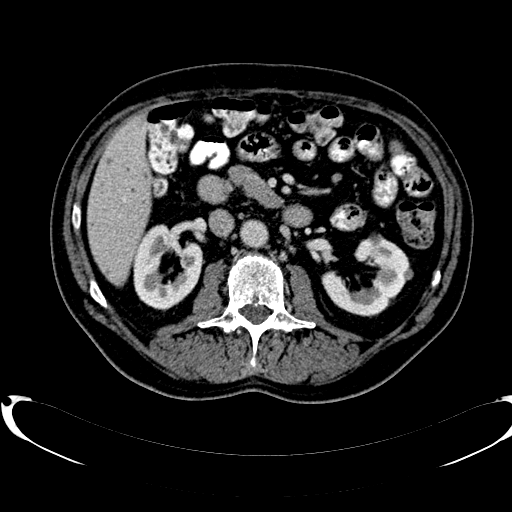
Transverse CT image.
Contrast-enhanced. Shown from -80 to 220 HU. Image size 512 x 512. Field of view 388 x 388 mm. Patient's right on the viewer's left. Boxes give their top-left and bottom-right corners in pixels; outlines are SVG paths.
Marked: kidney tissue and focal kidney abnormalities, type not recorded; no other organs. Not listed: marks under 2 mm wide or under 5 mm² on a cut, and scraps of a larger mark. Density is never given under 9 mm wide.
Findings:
The right renal parenchyma is at x1=133 y1=224 x2=205 y2=312. Left kidney tissue: outline M369 238L370 242L375 246L380 243L381 238L390 241L405 254L409 262V269L404 273V277L406 280L401 291L396 296H391L387 299L388 306L386 309L379 314L371 316L354 314L337 306L328 295L323 283V277L325 274L337 273L345 282L347 287L353 292H357L359 290L369 288L371 286L370 280L375 275L377 265L372 261H362L358 259L356 257L355 249L359 242Z.
[{"finding": "lesion", "kidney": "left", "site": "anterior part", "size": "10 x 8 mm", "location": "x1=369 y1=232 x2=382 y2=247"},
{"finding": "lesion", "kidney": "left", "site": "posterolateral part", "size": "9 x 7 mm", "location": "x1=386 y1=295 x2=398 y2=307"},
{"finding": "lesion", "kidney": "left", "site": "lateral part", "size": "9 x 8 mm", "location": "x1=403 y1=268 x2=415 y2=282"}]
No lesion is recorded in the right kidney on this cut.